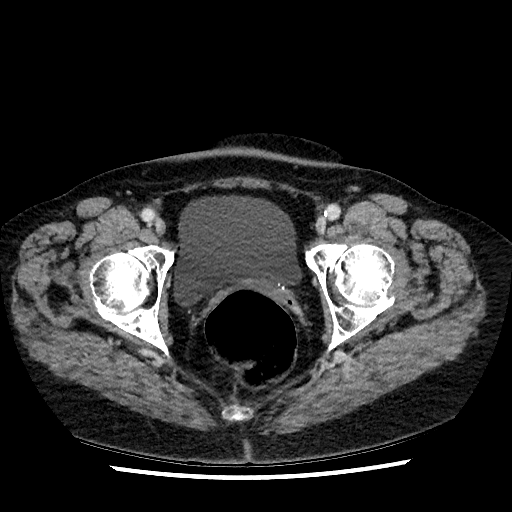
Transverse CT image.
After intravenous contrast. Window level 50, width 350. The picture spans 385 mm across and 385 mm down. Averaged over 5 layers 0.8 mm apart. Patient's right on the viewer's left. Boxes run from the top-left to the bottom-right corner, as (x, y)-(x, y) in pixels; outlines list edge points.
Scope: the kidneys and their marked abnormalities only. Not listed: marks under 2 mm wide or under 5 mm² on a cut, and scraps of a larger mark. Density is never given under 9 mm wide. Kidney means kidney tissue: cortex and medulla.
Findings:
The slice lies below the level of the kidneys, by roughly 18 cm; no kidney tissue is cut.